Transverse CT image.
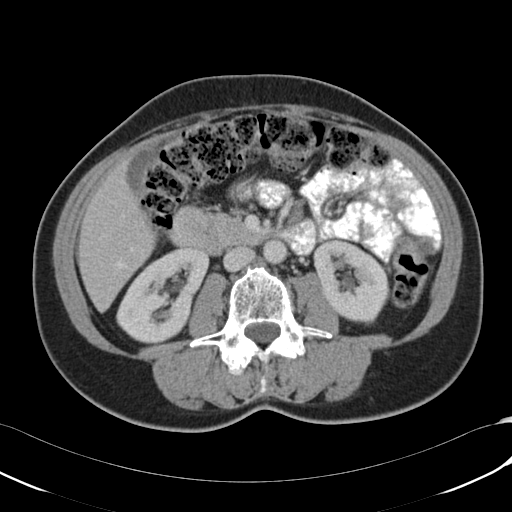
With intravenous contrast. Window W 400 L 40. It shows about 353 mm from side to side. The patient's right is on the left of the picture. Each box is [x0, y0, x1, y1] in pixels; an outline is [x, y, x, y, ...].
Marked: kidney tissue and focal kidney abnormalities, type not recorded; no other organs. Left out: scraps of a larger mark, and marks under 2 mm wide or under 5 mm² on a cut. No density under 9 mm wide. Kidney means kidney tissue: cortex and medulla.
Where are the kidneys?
The right renal parenchyma is at [115, 247, 211, 344]. Left kidney [313, 239, 391, 324], cut through its lower third.
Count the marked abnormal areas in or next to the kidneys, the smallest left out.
None.
No abnormality is recorded in either kidney on this cut.